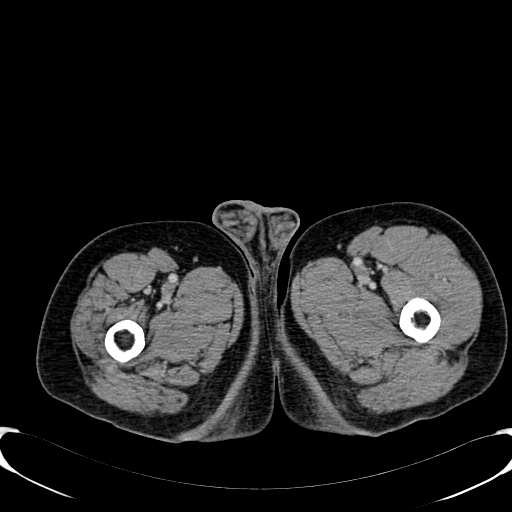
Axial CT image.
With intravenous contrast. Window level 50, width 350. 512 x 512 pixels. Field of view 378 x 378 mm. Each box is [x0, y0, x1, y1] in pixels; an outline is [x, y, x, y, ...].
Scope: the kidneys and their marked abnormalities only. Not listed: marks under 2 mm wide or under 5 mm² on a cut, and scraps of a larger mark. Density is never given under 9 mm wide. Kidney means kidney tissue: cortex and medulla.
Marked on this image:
No kidney is on this slice, which lies roughly 24 cm below the level of the kidney.